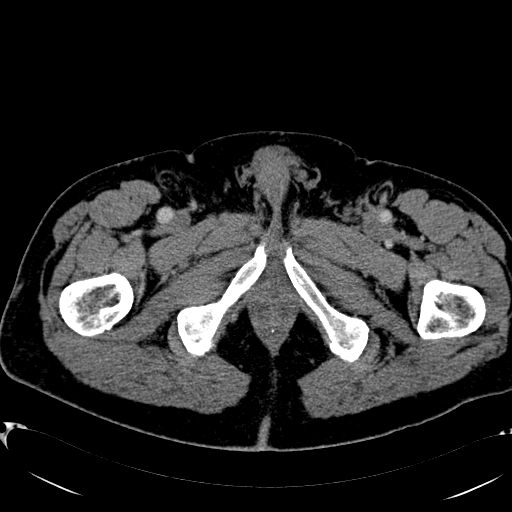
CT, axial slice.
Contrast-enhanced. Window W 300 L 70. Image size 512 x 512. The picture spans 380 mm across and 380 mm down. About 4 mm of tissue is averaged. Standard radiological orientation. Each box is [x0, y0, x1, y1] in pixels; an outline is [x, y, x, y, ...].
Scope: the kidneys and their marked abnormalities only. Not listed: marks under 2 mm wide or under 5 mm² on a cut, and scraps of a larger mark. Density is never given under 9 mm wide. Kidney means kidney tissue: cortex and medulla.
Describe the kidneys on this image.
The slice lies below the level of the kidney, by roughly 23 cm; no kidney tissue is cut.